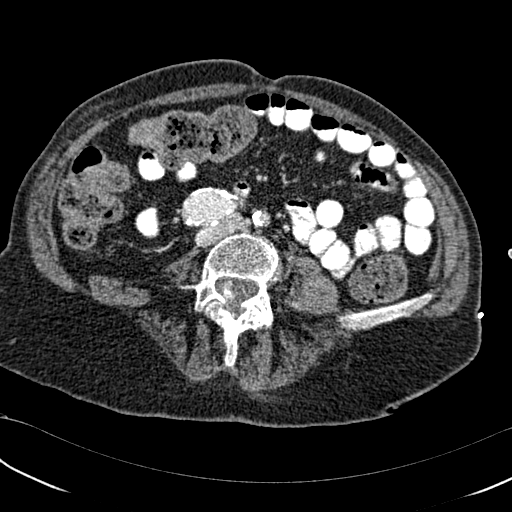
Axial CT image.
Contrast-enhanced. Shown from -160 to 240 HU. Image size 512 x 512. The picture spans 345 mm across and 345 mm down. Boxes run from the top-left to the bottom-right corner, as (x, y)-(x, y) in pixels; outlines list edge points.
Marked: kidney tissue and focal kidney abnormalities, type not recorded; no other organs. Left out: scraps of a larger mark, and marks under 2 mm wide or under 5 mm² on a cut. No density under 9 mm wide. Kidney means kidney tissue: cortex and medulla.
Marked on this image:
No kidney is on this slice, which lies about 3 cm below the level of the kidney.